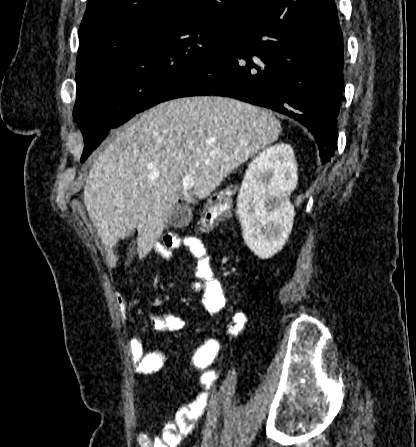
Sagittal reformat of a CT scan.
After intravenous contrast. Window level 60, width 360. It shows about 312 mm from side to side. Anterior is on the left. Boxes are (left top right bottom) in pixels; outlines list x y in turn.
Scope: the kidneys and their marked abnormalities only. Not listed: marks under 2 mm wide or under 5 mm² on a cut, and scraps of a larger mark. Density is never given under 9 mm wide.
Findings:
Right kidney tissue: outline (280 143 286 143 290 147 293 152 294 159 296 161 298 169 297 185 290 197 291 204 294 207 295 214 293 218 293 224 291 227 292 232 287 239 284 247 272 257 268 259 262 259 247 246 243 239 236 212 236 199 241 188 244 176 256 157 264 150).
The right kidney shows no marked focal lesion here.